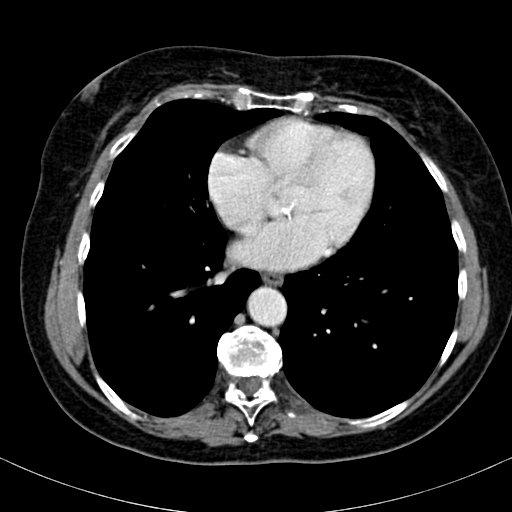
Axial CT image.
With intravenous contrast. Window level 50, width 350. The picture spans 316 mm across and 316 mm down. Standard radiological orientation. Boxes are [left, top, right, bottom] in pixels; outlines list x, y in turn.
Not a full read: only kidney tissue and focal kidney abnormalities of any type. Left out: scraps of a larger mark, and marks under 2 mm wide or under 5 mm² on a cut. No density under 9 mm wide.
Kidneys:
No kidney is on this slice, which lies roughly 4 cm above the level of the kidneys.